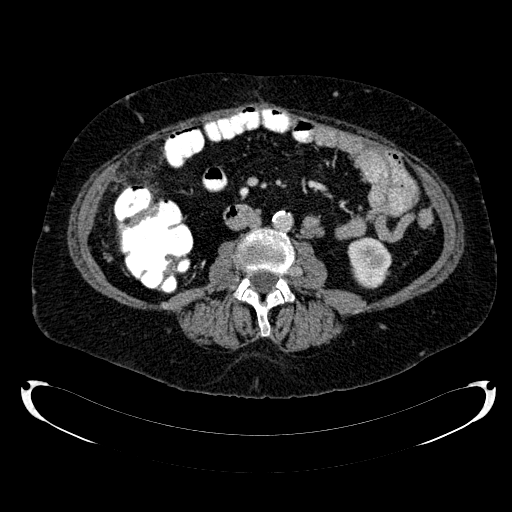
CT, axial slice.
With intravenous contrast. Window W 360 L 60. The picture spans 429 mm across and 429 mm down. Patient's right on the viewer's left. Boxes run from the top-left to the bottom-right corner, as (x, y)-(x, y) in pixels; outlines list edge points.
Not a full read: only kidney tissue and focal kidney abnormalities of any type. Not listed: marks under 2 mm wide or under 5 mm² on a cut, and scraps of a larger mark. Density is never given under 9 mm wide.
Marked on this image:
No right kidney on this image. Left kidney (346, 236)-(393, 291), at the level of its lower third.